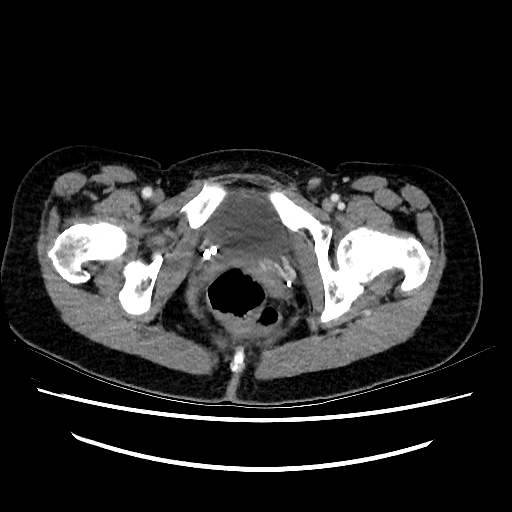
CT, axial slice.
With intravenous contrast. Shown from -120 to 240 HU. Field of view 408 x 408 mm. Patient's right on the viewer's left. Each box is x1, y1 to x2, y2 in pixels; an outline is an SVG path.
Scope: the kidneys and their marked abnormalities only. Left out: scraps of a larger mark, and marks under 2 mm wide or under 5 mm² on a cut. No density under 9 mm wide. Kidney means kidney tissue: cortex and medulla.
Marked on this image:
No kidney is on this slice, which lies roughly 21 cm below the level of the kidneys.